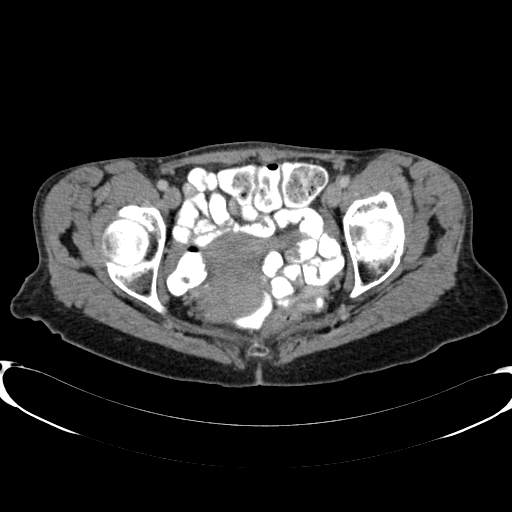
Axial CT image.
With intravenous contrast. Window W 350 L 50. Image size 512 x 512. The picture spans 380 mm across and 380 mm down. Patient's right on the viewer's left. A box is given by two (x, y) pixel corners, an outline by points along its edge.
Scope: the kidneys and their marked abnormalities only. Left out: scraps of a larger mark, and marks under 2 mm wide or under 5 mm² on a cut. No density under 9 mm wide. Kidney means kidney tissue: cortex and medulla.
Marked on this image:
The slice lies below the level of the kidneys, by roughly 13 cm; no kidney tissue is cut.